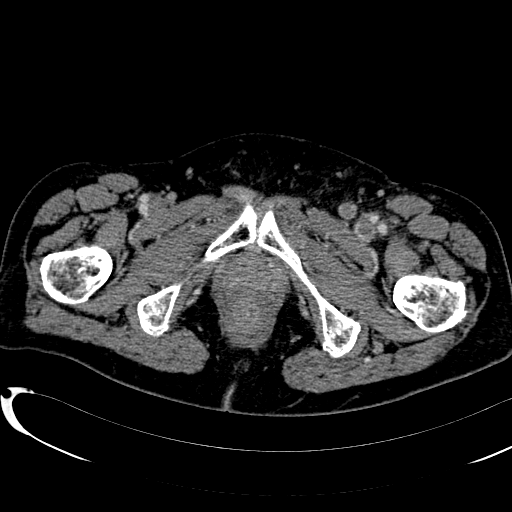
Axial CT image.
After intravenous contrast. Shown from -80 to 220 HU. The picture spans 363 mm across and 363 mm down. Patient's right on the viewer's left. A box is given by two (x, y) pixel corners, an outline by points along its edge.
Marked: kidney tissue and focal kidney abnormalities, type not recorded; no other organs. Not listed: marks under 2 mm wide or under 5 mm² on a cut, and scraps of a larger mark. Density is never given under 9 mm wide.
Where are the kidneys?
No kidney is on this slice, which lies about 16 cm below the level of the kidneys.
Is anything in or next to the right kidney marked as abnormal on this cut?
No.
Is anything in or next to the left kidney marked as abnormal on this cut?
No.